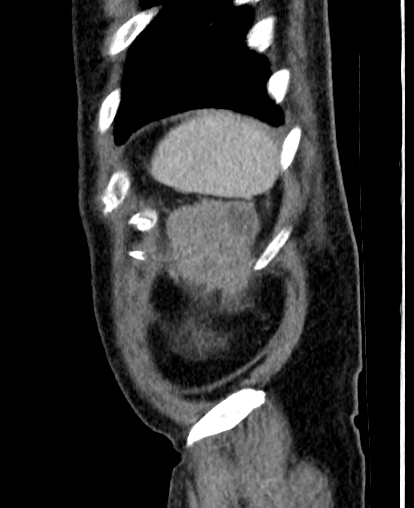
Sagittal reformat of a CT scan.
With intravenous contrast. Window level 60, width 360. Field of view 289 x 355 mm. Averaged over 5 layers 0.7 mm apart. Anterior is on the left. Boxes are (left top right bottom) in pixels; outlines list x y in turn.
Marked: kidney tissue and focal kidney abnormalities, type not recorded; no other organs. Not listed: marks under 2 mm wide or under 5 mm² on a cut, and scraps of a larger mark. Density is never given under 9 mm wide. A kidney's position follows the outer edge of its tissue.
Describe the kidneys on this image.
On the left, this cut meets only the focal lesion; it joins the kidney tissue on other slices.
- 77 mm focal lesion of the left kidney, outline (204 201 242 202 251 205 258 213 259 229 252 236 250 243 252 249 252 265 250 281 247 290 248 295 245 297 239 299 229 299 221 294 206 293 194 288 184 275 182 268 170 245 169 240 172 237 169 234 167 226 168 223 174 219 175 212 182 208 194 206); mean about 60 HU.